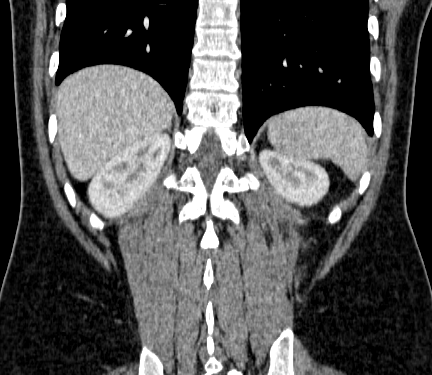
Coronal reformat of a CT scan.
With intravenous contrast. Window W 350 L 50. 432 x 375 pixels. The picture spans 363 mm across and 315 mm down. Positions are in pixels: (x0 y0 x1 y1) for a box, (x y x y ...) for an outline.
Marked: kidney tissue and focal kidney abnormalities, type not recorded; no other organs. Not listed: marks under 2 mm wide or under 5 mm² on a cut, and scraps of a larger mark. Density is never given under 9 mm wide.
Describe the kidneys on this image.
The right renal parenchyma is at (87 132 172 223). The left renal parenchyma is at (257 148 331 209).
No focal abnormality is marked in either kidney on this image.